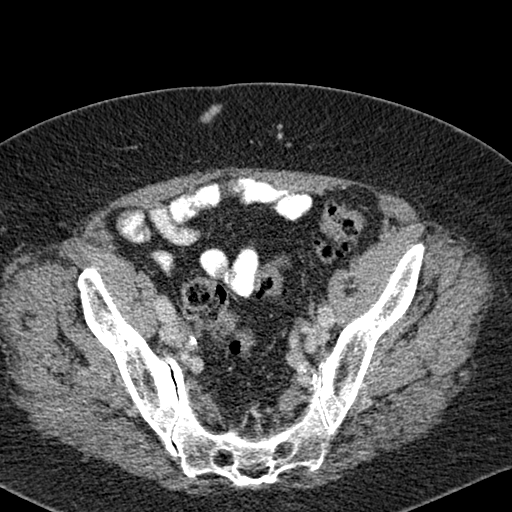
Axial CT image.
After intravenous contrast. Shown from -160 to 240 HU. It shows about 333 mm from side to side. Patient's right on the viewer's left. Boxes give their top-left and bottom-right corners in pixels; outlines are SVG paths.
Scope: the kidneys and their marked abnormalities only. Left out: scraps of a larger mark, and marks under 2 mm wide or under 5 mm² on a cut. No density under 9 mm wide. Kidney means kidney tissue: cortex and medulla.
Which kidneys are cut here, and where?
This slice is roughly 10 cm below the level of the kidneys and shows no kidney.
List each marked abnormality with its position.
None.